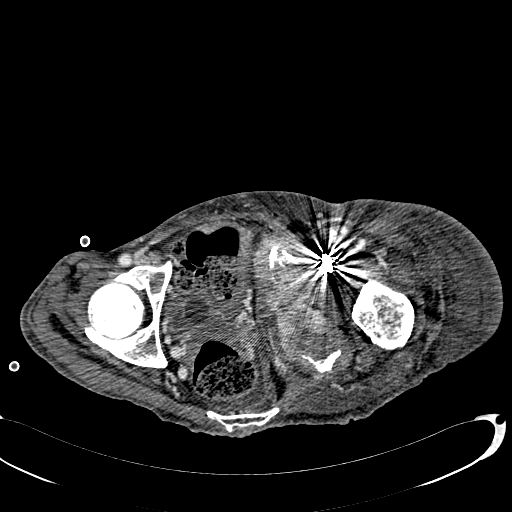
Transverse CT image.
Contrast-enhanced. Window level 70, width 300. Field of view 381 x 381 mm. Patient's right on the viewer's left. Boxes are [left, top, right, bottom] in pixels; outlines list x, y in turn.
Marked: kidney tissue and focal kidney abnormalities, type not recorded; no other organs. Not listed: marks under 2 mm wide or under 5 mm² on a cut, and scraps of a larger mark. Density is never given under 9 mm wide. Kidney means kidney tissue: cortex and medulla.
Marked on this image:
This slice is roughly 12 cm below the level of the kidney and shows no kidney.